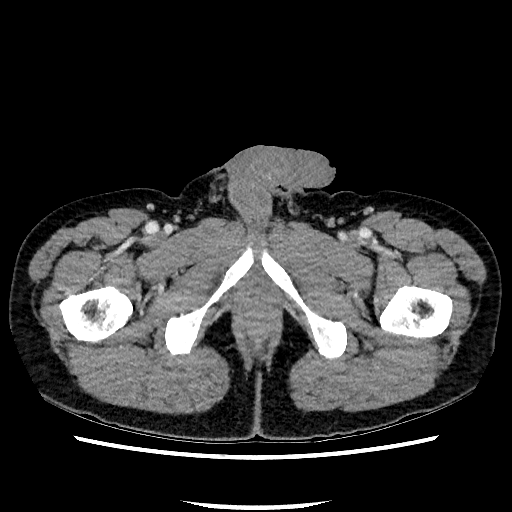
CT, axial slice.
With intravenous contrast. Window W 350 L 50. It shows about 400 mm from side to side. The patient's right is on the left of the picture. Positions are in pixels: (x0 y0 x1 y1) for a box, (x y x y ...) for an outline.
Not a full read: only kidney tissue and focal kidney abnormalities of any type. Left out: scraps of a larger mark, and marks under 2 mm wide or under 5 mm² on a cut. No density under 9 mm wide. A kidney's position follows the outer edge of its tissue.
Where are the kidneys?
No kidney is on this slice, which lies roughly 24 cm below the level of the kidneys.
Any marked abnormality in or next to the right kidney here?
No.
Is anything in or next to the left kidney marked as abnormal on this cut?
No.